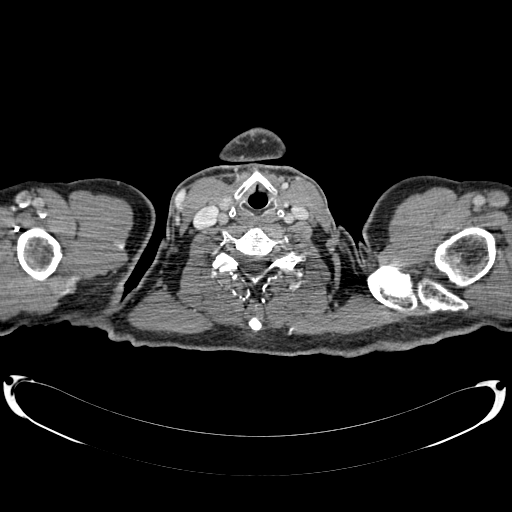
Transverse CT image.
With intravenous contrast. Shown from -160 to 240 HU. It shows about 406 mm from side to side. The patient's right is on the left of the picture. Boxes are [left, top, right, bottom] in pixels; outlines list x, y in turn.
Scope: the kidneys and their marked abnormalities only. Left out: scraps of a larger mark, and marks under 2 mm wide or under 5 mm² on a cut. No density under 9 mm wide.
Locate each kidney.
No kidney is on this slice, which lies roughly 33 cm above the level of the kidneys.
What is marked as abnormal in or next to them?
None.